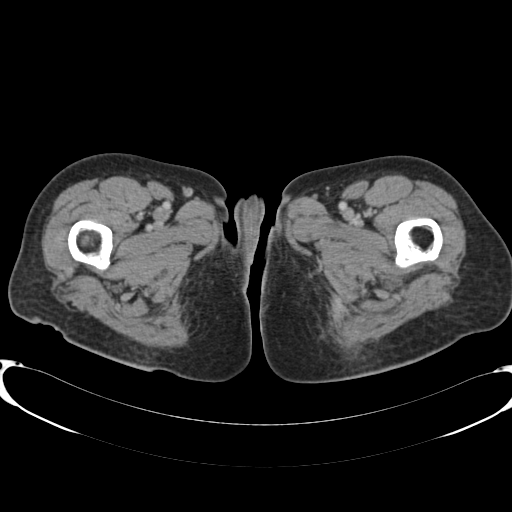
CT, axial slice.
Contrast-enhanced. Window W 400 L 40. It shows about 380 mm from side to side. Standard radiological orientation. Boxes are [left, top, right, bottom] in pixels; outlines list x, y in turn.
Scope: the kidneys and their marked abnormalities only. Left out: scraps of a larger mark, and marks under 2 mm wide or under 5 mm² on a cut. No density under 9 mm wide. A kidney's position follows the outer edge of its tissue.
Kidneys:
The slice lies below the level of the kidneys, by about 23 cm; no kidney tissue is cut.